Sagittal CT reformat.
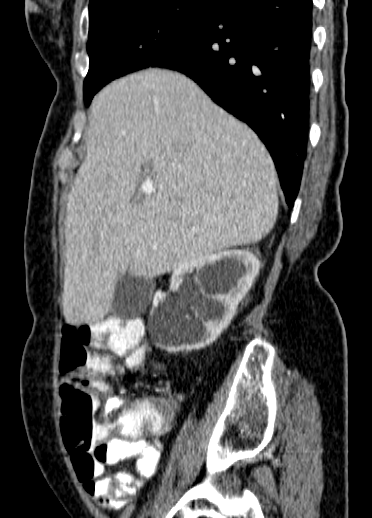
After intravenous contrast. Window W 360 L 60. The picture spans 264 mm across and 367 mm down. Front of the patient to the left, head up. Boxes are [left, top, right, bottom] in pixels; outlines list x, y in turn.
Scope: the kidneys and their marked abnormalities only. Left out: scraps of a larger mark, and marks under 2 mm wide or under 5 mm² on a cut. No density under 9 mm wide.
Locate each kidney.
Right kidney tissue: outline [238, 249, 253, 252, 260, 264, 260, 269, 247, 296, 241, 302, 237, 309, 237, 313, 234, 315, 226, 330, 212, 343, 206, 347, 202, 347, 198, 351, 186, 349, 184, 351, 174, 352, 162, 346, 188, 345, 190, 343, 194, 343, 200, 340, 206, 326, 205, 320, 218, 319, 222, 311, 222, 300, 219, 298, 214, 298, 216, 294, 228, 294, 232, 291, 229, 290, 227, 286, 233, 281, 235, 281, 244, 269, 242, 266, 234, 260, 223, 260, 217, 263, 212, 263, 210, 265, 205, 265, 201, 267, 192, 277, 190, 277, 182, 284, 180, 284, 175, 290, 171, 290, 170, 280, 175, 271, 186, 264, 198, 260, 200, 256, 203, 256, 205, 254, 214, 254, 216, 252, 232, 252].
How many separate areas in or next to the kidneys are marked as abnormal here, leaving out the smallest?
None.
No focal abnormality is marked in the right kidney on this image.